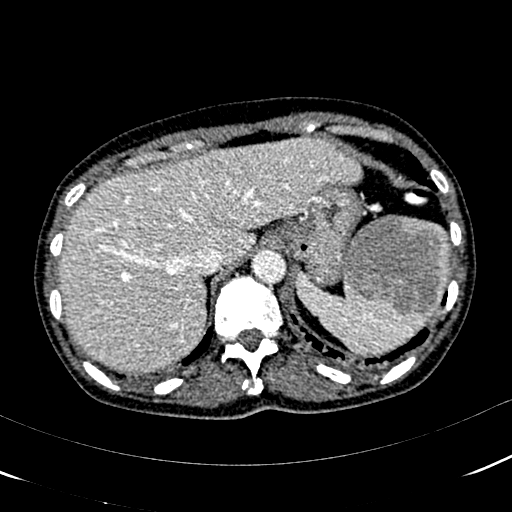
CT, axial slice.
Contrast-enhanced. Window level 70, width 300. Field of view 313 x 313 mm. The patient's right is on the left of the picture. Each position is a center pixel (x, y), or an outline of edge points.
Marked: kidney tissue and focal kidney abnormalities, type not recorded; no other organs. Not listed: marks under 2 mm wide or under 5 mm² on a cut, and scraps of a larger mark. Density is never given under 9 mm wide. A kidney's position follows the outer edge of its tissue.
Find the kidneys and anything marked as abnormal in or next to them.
This slice is less than 3 cm above the level of the kidneys and shows no kidney.